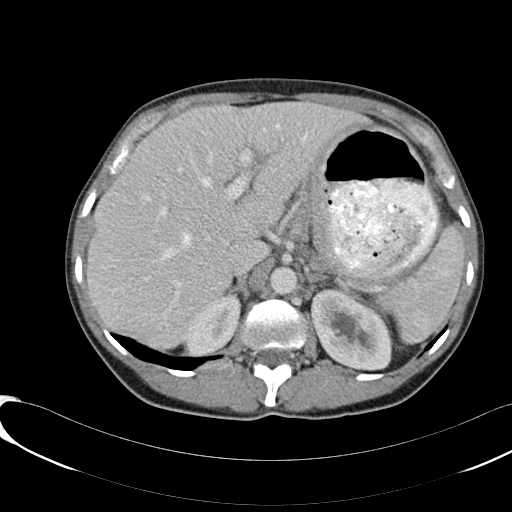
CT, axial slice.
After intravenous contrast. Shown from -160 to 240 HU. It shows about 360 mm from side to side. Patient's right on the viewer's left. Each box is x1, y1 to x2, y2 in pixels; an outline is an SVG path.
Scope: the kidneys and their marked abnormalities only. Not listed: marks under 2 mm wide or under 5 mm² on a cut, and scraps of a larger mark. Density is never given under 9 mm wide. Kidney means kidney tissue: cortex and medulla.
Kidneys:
Right kidney x1=184 y1=294 x2=242 y2=358; the slice crosses its upper pole. The left renal parenchyma is at x1=309 y1=288 x2=393 y2=372; the slice crosses its upper pole.
No focal abnormality is marked in either kidney on this image.